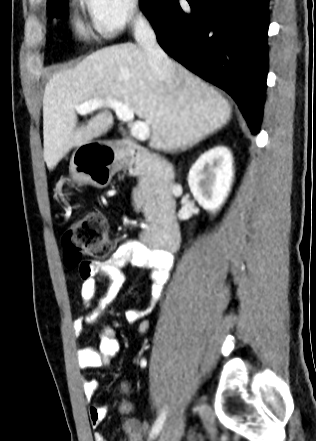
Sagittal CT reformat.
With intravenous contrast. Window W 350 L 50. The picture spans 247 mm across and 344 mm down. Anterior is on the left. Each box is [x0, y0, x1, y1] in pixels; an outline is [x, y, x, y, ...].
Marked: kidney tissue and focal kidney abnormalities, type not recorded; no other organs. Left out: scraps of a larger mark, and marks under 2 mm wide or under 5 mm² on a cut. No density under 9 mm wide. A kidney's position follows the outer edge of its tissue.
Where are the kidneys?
Right kidney tissue: outline [218, 146, 226, 147, 232, 151, 234, 160, 234, 176, 229, 185, 228, 195, 223, 201, 223, 203, 215, 211, 209, 211, 204, 209, 198, 202, 191, 191, 187, 179, 193, 164, 199, 156, 211, 148].
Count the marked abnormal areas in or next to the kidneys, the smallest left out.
None.
The right kidney shows no marked lesion here.